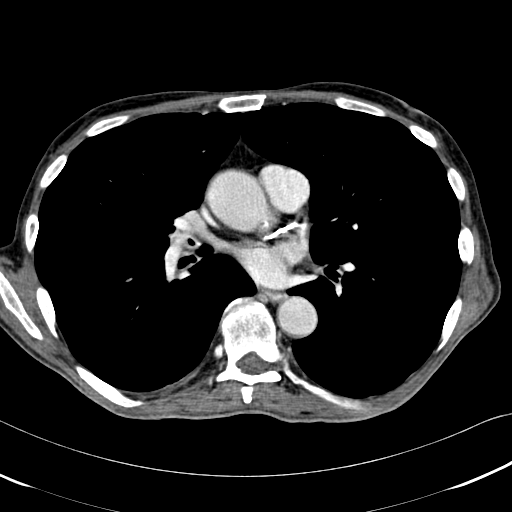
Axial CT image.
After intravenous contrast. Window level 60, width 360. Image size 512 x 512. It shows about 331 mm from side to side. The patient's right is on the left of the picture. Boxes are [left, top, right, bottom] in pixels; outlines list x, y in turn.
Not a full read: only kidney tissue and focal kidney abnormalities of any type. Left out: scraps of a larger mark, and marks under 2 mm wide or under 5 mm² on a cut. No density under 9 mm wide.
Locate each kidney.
This slice is roughly 10 cm above the level of the kidneys and shows no kidney.
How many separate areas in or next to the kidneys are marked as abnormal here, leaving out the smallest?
None.